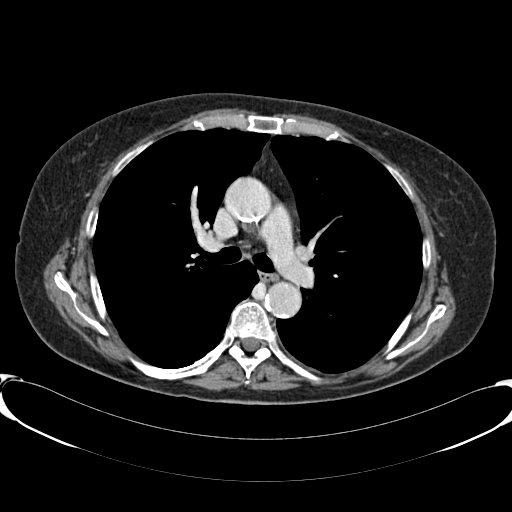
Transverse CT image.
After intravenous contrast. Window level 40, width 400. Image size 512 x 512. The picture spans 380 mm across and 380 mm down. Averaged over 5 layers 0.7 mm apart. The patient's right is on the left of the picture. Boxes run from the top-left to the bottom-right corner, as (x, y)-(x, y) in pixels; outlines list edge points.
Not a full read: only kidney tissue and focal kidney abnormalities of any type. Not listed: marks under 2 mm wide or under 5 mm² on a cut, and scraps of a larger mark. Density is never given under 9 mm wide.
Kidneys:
The slice lies above the level of the kidney, by about 19 cm; no kidney tissue is cut.